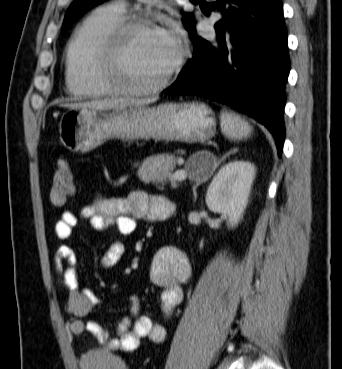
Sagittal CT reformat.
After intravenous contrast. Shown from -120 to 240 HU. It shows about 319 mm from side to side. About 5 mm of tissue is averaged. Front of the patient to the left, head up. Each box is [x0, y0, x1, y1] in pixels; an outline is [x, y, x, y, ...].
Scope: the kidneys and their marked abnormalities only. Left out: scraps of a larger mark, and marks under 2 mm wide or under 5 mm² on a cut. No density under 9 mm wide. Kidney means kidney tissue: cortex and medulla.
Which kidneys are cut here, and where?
Left kidney [205, 158, 257, 226].
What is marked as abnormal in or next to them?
No abnormality is recorded in the left kidney on this cut.